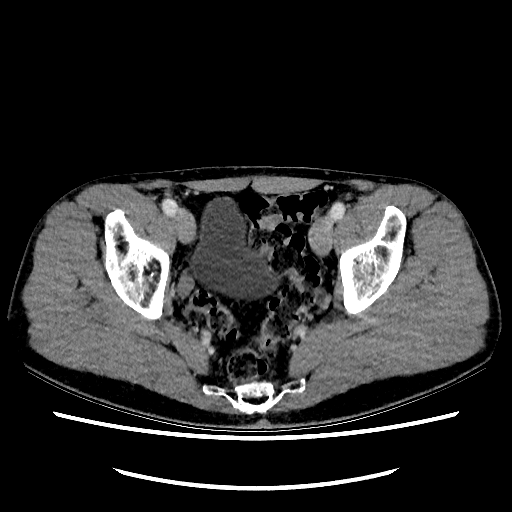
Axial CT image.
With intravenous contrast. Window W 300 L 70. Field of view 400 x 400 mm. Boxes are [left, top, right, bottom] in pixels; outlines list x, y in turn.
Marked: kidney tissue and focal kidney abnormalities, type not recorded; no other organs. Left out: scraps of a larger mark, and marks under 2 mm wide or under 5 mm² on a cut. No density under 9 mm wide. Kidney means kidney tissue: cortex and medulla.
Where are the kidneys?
The slice lies below the level of the kidneys, by roughly 16 cm; no kidney tissue is cut.
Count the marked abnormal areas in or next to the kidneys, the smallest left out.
None.